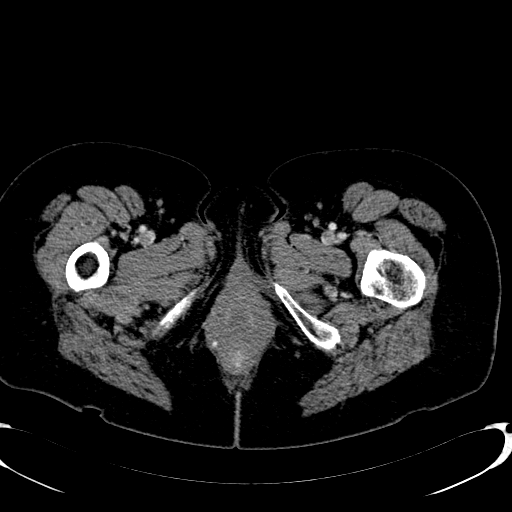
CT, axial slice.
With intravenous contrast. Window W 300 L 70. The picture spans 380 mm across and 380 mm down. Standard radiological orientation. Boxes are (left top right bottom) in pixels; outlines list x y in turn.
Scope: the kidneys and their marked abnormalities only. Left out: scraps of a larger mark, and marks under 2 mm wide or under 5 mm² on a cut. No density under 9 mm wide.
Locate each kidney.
This slice is about 21 cm below the level of the kidneys and shows no kidney.
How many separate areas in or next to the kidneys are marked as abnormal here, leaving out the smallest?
None.